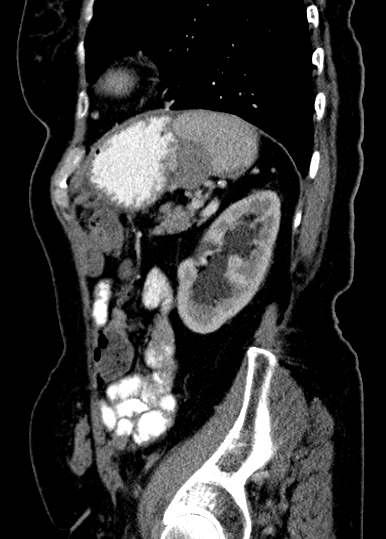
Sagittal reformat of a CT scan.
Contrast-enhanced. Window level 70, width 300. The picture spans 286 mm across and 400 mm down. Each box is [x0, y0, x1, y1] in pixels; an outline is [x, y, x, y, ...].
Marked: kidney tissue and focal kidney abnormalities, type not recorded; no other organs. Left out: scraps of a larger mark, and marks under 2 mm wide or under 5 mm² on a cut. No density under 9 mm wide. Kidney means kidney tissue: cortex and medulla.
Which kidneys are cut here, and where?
Left kidney [175, 189, 283, 336].
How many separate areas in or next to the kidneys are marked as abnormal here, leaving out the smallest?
None.
The left kidney shows no marked lesion here.